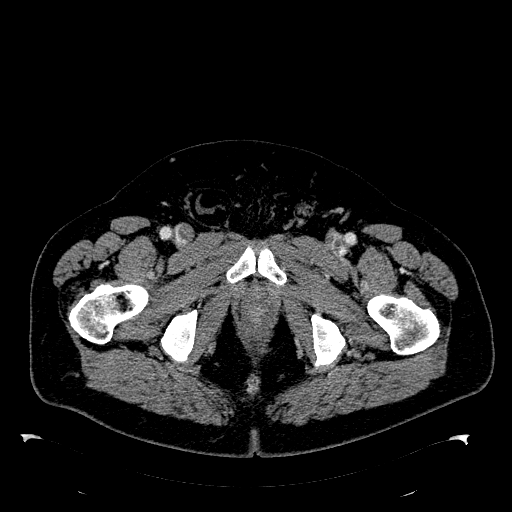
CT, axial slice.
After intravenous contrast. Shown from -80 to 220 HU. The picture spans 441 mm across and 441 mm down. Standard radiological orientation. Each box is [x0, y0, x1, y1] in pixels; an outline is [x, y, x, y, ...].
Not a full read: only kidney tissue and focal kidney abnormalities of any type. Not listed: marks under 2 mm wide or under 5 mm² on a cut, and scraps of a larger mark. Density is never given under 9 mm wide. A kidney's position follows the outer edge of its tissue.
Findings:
The slice lies below the level of the kidneys, by about 21 cm; no kidney tissue is cut.